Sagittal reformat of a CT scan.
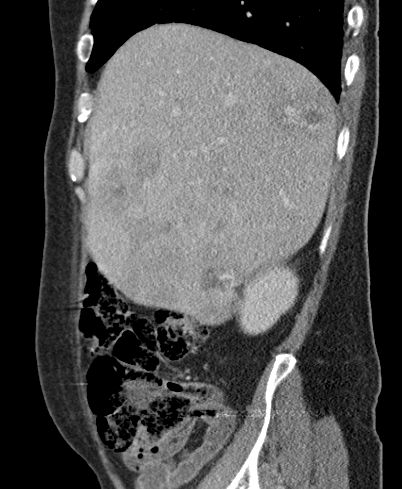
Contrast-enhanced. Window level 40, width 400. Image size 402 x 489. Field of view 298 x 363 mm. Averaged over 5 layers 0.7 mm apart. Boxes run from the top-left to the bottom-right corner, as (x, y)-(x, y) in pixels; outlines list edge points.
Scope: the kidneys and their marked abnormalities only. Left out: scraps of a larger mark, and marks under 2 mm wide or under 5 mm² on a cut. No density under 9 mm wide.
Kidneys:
The right renal parenchyma is at (238, 266)-(299, 336).
The right kidney shows no marked focal lesion here.